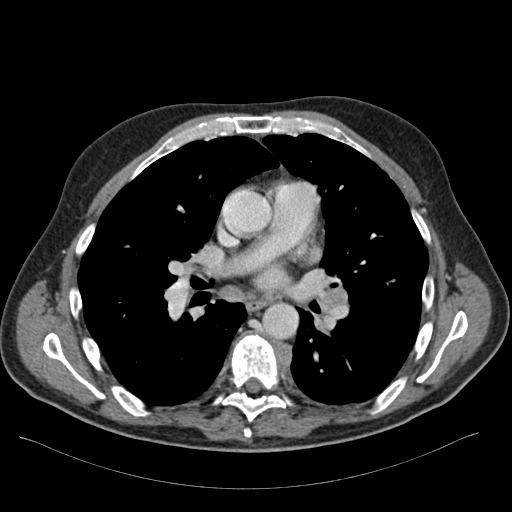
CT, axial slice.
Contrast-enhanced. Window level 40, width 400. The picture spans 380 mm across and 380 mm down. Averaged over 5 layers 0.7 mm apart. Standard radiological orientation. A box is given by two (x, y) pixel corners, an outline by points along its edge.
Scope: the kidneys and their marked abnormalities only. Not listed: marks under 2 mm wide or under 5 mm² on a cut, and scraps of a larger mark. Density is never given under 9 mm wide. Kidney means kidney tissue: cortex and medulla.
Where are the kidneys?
This slice is about 14 cm above the level of the kidneys and shows no kidney.
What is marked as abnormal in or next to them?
None.